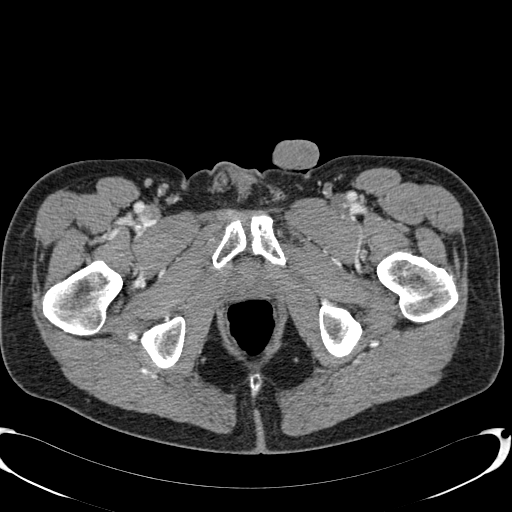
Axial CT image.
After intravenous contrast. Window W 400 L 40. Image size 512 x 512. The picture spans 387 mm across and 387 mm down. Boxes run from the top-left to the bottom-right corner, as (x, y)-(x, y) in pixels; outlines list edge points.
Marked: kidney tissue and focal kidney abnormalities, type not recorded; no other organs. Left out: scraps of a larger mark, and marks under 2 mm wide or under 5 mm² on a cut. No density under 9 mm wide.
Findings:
No kidney is on this slice, which lies about 26 cm below the level of the kidney.